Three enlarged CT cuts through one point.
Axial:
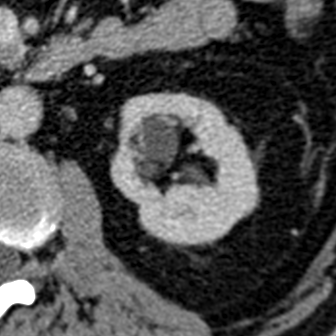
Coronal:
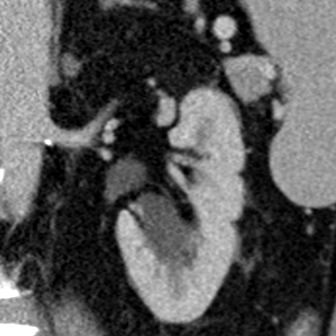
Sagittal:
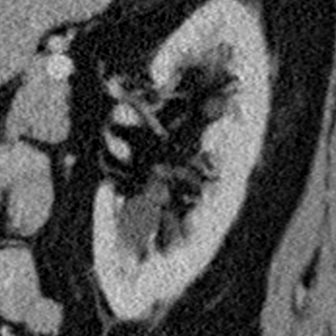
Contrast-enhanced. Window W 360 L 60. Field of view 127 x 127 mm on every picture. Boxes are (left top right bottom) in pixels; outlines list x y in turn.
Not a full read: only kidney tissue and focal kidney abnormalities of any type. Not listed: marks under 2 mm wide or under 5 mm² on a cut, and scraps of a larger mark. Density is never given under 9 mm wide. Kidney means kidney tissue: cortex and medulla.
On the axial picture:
Left kidney (108 90 261 247).
Area marked in the left renal sinus, at (144 119 177 157); like every area marked in the sinus, possibly part of the collecting system rather than a lesion; attenuation near 5 HU, near water density. Marked area at the sinus of the left kidney, at (183 165 210 186).
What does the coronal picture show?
Left kidney tissue: outline (199 88 210 89 216 92 228 103 236 116 239 133 244 144 245 162 242 177 245 188 245 198 242 213 236 224 239 246 229 268 225 273 222 284 203 314 195 322 190 324 169 324 160 321 154 315 133 285 125 267 122 251 117 240 117 220 123 211 140 214 140 222 143 233 148 238 148 242 157 247 162 256 168 261 185 261 193 254 195 248 193 239 193 232 195 229 195 214 189 201 188 193 194 179 195 164 200 157 193 150 184 149 173 144 171 142 171 134 180 122 181 102 183 98 189 92).
Area marked in the left renal sinus, at (139 193 179 232).
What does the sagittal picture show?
Left kidney tissue: outline (212 0 238 0 244 3 258 16 262 25 265 47 271 67 270 99 262 149 255 167 248 178 242 205 238 214 206 268 178 297 168 303 157 304 138 319 131 321 123 320 116 316 113 312 93 271 94 198 98 189 102 185 109 183 113 186 115 194 121 205 122 238 128 245 135 246 142 257 146 256 151 248 159 252 165 251 175 239 183 235 190 213 205 187 213 177 212 162 206 154 204 140 208 128 220 117 226 106 235 84 235 79 224 67 220 60 217 62 207 61 194 63 190 65 180 74 177 81 169 88 158 88 155 86 151 69 154 58 165 41 197 10).
Marked area at the sinus of the left kidney, at (120 197 157 232).
Axial (144 119 177 157), coronal (139 193 179 232) and sagittal (120 197 157 232) show the same marked area: left renal sinus.